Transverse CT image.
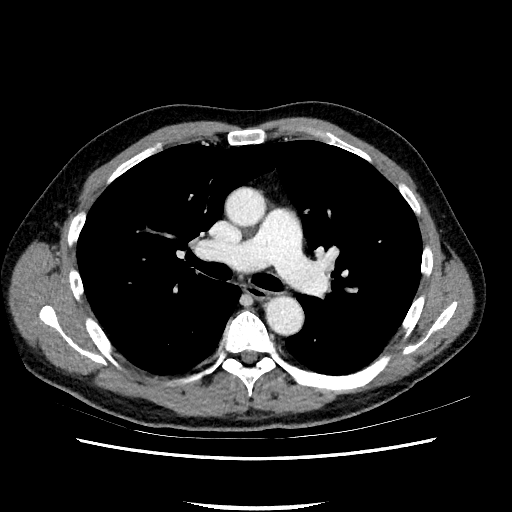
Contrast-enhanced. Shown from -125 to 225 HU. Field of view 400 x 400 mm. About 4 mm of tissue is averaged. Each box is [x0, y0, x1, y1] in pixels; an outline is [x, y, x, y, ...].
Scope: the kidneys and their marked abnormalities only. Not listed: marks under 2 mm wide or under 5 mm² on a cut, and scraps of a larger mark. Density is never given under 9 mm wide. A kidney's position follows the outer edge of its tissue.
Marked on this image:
This slice is roughly 16 cm above the level of the kidneys and shows no kidney.